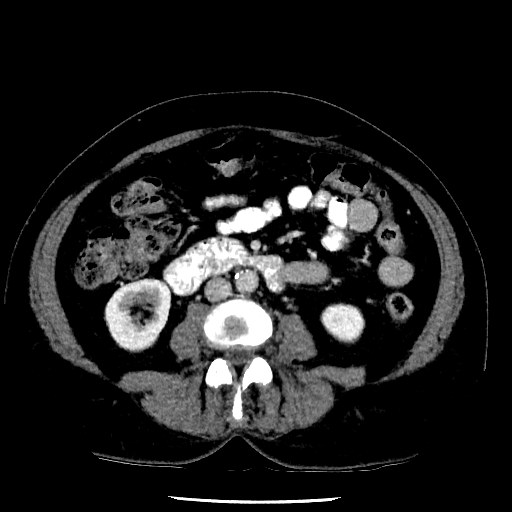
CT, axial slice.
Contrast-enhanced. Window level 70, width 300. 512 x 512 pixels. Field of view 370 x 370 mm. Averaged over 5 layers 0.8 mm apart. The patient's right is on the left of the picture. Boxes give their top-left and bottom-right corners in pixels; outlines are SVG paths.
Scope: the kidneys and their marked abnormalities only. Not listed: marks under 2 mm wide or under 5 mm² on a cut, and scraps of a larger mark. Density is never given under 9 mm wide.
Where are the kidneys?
Right kidney tissue: x1=104 y1=276 x2=173 y2=352. Left kidney x1=321 y1=303 x2=365 y2=342, cut through its lower third.
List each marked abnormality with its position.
No focal abnormality is marked in either kidney on this image.